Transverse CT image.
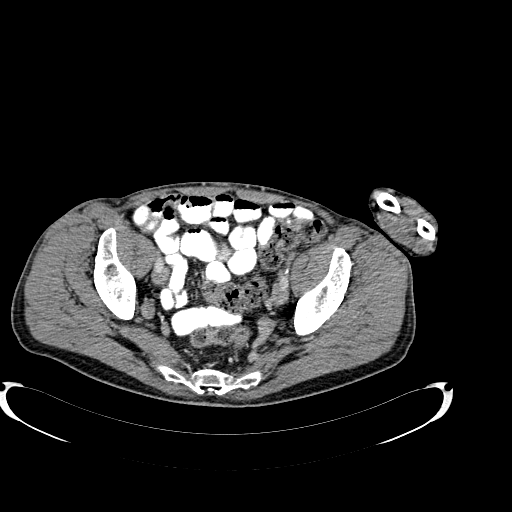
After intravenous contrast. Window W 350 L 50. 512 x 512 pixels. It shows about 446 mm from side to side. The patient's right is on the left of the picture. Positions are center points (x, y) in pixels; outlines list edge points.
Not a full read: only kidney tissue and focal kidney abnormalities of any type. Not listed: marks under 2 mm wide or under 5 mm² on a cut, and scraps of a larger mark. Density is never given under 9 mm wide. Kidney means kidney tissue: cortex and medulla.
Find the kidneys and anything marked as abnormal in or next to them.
The slice lies below the level of the kidneys, by about 11 cm; no kidney tissue is cut.